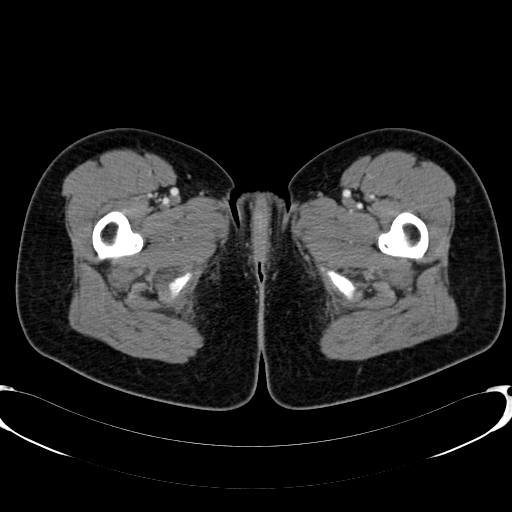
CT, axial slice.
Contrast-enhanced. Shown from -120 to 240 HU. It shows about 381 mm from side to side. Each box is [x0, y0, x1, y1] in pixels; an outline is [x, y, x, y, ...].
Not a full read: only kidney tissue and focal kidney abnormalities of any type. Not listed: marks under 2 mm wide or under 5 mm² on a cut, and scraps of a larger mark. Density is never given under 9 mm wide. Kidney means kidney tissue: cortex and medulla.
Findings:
No kidney is on this slice, which lies about 22 cm below the level of the kidneys.